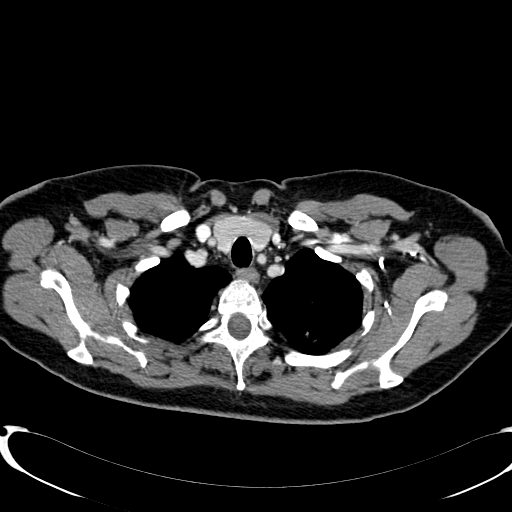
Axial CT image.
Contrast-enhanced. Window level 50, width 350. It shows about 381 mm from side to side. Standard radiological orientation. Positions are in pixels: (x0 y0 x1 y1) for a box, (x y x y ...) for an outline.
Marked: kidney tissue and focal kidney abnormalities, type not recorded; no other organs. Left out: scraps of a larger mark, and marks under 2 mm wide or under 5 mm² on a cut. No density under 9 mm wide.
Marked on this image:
This slice is roughly 23 cm above the level of the kidneys and shows no kidney.